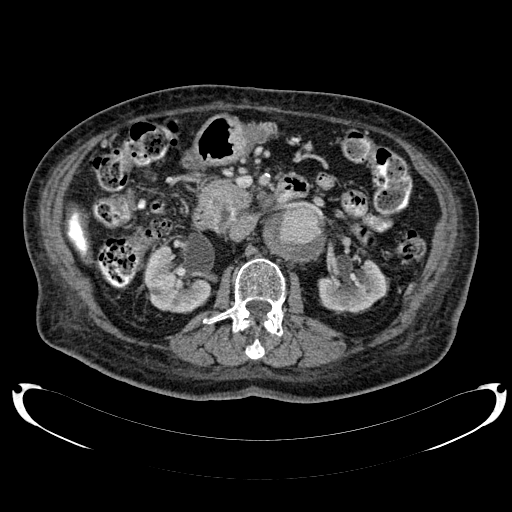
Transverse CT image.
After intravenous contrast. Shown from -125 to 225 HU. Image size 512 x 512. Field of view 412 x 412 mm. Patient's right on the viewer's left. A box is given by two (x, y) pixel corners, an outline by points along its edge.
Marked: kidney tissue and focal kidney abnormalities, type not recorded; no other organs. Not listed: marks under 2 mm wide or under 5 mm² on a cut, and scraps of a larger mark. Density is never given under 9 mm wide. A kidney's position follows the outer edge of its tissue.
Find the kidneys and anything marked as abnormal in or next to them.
Right kidney tissue: outline (163, 247) (168, 247) (170, 249) (172, 255) (170, 262) (170, 264) (172, 266) (171, 271) (175, 275) (176, 285) (178, 287) (180, 285) (187, 287) (194, 281) (204, 281) (210, 287) (210, 293) (207, 300) (202, 305) (192, 311) (175, 312) (170, 310) (164, 310) (156, 306) (149, 296) (150, 293) (157, 296) (161, 293) (161, 291) (157, 287) (148, 288) (147, 284) (145, 283) (145, 274) (149, 259) (155, 252), cut through its mid portion. The left renal parenchyma is at (316, 259)-(389, 314), at the level of its mid portion.
The right kidney has a lesion of 10 x 7 mm, lateral part, at (148, 286)-(162, 297). 6 x 6 mm lesion of the right kidney, posterior part, at (171, 298)-(181, 307). Lesion of the left kidney, at (365, 287)-(371, 295); under 5 mm on this cut.